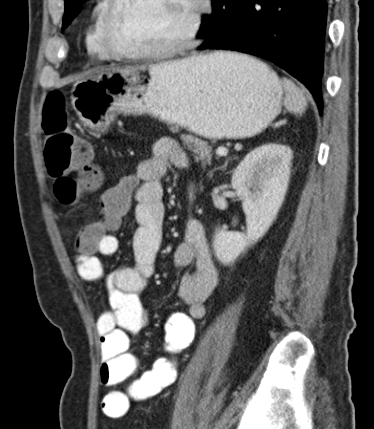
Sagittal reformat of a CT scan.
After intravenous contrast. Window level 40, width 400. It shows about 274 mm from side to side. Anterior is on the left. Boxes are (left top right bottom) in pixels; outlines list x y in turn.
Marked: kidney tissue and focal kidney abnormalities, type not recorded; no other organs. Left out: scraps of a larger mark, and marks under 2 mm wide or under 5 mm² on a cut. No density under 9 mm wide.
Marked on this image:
Left kidney (211 142 294 266).
No lesion is recorded in the left kidney on this cut.